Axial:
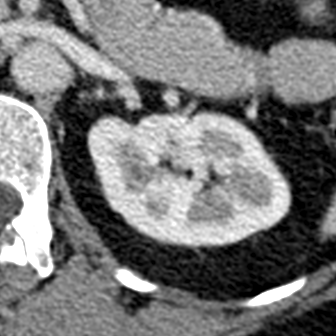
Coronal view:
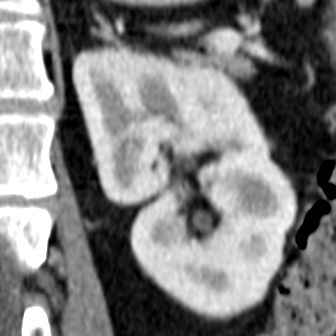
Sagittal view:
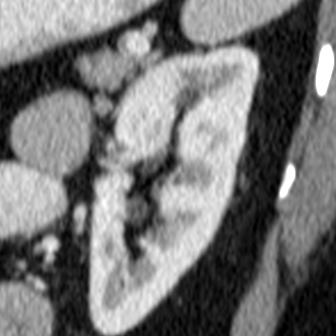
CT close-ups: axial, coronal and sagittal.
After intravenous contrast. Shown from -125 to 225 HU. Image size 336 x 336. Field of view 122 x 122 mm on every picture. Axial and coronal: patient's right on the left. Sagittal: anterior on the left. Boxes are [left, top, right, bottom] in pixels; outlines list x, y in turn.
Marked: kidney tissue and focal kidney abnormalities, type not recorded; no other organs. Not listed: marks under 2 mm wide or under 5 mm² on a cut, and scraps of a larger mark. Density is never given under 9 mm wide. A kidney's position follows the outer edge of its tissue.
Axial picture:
Left kidney tissue: outline [169, 113, 181, 113, 183, 115, 218, 113, 220, 115, 232, 117, 236, 122, 241, 122, 248, 129, 252, 129, 259, 140, 260, 146, 266, 150, 273, 163, 280, 168, 280, 173, 287, 183, 287, 189, 291, 191, 291, 203, 287, 205, 286, 213, 277, 224, 268, 229, 261, 229, 255, 233, 249, 234, 247, 238, 237, 240, 233, 243, 220, 243, 218, 245, 189, 245, 187, 243, 170, 243, 165, 240, 155, 240, 151, 238, 149, 234, 143, 233, 133, 225, 128, 224, 122, 216, 118, 215, 114, 211, 109, 201, 104, 197, 102, 183, 98, 176, 95, 162, 91, 160, 91, 154, 88, 149, 88, 136, 91, 131, 91, 127, 94, 126, 102, 117, 116, 117, 120, 122, 135, 126, 145, 117, 149, 117, 151, 115, 167, 115].
No abnormality is recorded in the left kidney on this cut.
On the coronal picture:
Left kidney tissue: outline [114, 47, 134, 48, 147, 52, 153, 56, 164, 56, 179, 65, 209, 65, 224, 74, 242, 92, 248, 105, 264, 130, 269, 142, 273, 161, 278, 165, 287, 180, 293, 186, 296, 197, 296, 218, 292, 228, 285, 235, 282, 250, 282, 261, 278, 270, 273, 274, 265, 294, 256, 304, 241, 312, 227, 315, 222, 318, 199, 313, 181, 303, 177, 298, 164, 290, 147, 272, 143, 270, 132, 248, 132, 228, 137, 220, 141, 208, 139, 206, 117, 206, 112, 202, 103, 189, 95, 150, 89, 138, 84, 112, 79, 104, 73, 69, 75, 59, 81, 52, 88, 49].
No focal abnormality is marked in the left kidney on this image.
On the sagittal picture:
Left kidney tissue: outline [208, 48, 249, 48, 254, 53, 259, 67, 252, 103, 247, 110, 245, 138, 238, 162, 238, 171, 234, 175, 229, 204, 220, 219, 213, 238, 202, 254, 197, 257, 187, 271, 181, 275, 174, 287, 152, 309, 151, 312, 132, 329, 114, 335, 104, 335, 97, 330, 92, 321, 89, 308, 91, 272, 89, 249, 92, 220, 97, 203, 97, 185, 103, 177, 107, 177, 114, 182, 126, 182, 124, 195, 124, 203, 126, 207, 124, 253, 130, 263, 135, 263, 141, 253, 141, 240, 147, 236, 154, 224, 160, 218, 159, 202, 161, 190, 166, 181, 177, 169, 179, 131, 194, 104, 194, 101, 191, 98, 182, 98, 179, 100, 176, 113, 172, 121, 172, 129, 168, 133, 165, 145, 160, 148, 127, 148, 116, 143, 114, 129, 119, 108, 122, 105, 128, 91, 134, 87, 142, 74, 147, 72, 154, 65, 161, 64, 168, 57, 182, 56, 190, 52, 203, 52].
No abnormality is recorded in the left kidney on this cut.